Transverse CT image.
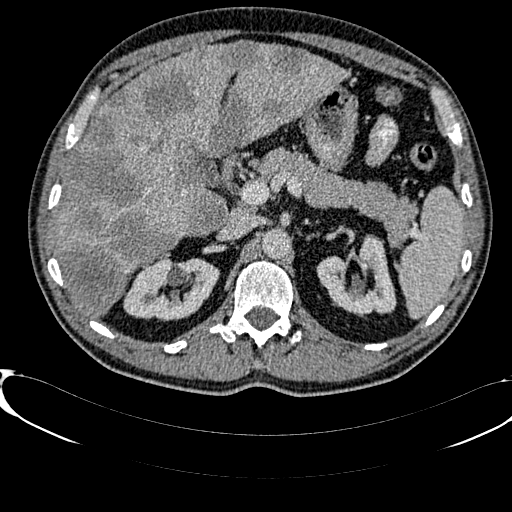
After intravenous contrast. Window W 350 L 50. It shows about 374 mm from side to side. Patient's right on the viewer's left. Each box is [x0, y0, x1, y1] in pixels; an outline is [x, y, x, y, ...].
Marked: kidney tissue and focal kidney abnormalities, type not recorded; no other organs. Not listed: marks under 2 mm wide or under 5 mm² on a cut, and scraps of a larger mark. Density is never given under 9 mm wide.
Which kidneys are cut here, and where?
Right kidney tissue: outline [163, 259, 170, 259, 172, 261, 175, 261, 167, 275, 167, 283, 171, 284, 165, 287, 168, 289, 161, 289, 159, 291, 160, 294, 164, 295, 165, 297, 170, 295, 179, 295, 179, 297, 183, 301, 185, 299, 185, 295, 187, 294, 185, 293, 188, 292, 190, 287, 193, 290, 193, 289, 193, 283, 196, 282, 194, 281, 194, 278, 190, 273, 187, 274, 184, 272, 178, 266, 178, 263, 183, 263, 194, 259, 205, 261, 206, 263, 211, 264, 213, 267, 217, 268, 219, 271, 218, 281, 216, 282, 215, 286, 212, 288, 211, 293, 205, 299, 199, 309, 183, 318, 164, 320, 158, 319, 157, 316, 153, 316, 152, 318, 144, 318, 134, 317, 136, 316, 127, 313, 125, 308, 125, 300, 127, 294, 130, 291, 131, 286, 133, 285, 134, 281, 136, 280, 140, 272, 143, 271, 146, 267, 150, 267, 157, 261]. Left kidney [315, 235, 398, 317].
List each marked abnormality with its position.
- Right renal focal lesion, at [142, 292, 158, 305]; only its edge is cut here.
- 1.9 x 1.6 cm focal lesion of the right kidney, anterior part, at [166, 262, 192, 287]; about 15 HU inside, close to water in density, hypodense to the adjacent parenchyma (105 HU).
No focal lesion is recorded in the left kidney on this cut.